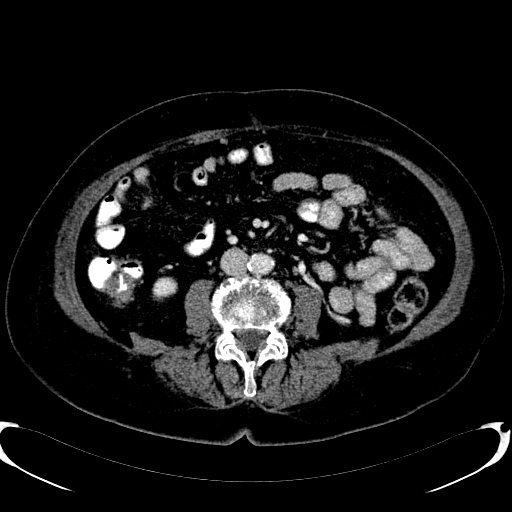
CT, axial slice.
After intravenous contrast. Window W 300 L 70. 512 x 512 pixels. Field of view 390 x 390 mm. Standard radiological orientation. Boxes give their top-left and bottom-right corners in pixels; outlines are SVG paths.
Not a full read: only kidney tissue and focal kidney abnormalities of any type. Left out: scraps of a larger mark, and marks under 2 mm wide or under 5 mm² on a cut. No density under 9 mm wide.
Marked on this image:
Right kidney tissue: x1=150 y1=275 x2=179 y2=305; the slice crosses its lower pole. The left kidney is not seen on this cut.
The right kidney shows no marked abnormality here.